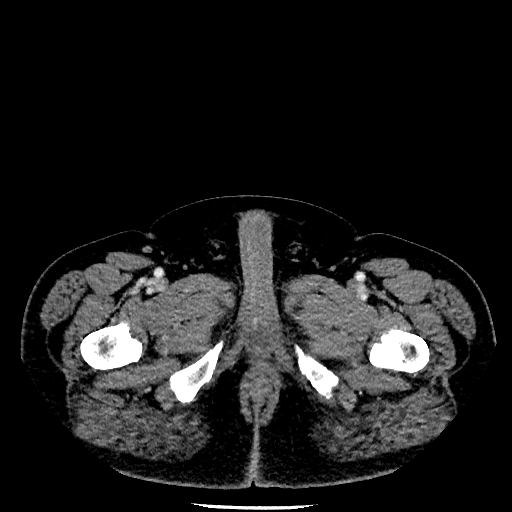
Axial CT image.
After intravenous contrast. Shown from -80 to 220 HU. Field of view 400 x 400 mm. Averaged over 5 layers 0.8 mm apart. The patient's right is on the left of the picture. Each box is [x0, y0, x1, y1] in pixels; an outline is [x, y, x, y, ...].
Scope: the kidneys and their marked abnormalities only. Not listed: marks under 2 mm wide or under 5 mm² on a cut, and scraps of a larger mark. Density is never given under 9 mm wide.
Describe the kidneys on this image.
No kidney is on this slice, which lies roughly 22 cm below the level of the kidney.